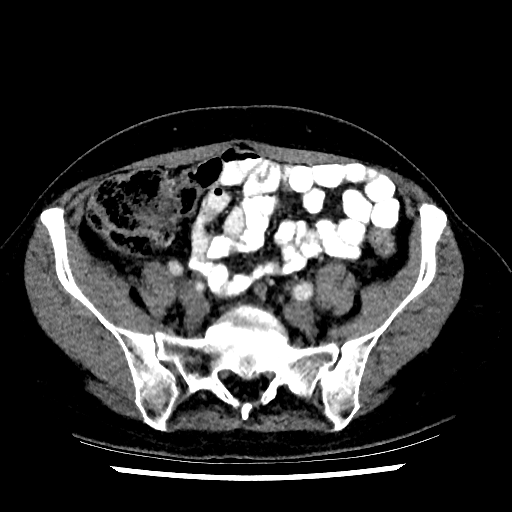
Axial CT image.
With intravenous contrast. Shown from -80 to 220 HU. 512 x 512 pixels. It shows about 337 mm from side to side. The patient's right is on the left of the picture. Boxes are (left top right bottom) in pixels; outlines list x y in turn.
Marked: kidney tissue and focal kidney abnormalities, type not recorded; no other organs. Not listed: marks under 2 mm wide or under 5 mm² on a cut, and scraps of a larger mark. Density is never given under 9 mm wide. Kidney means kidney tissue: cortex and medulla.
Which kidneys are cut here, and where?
This slice is about 7 cm below the level of the kidneys and shows no kidney.
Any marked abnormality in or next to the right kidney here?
No.
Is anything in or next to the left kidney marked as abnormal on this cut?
No.